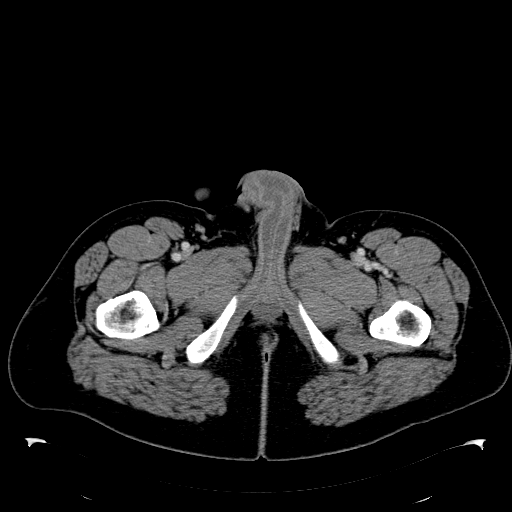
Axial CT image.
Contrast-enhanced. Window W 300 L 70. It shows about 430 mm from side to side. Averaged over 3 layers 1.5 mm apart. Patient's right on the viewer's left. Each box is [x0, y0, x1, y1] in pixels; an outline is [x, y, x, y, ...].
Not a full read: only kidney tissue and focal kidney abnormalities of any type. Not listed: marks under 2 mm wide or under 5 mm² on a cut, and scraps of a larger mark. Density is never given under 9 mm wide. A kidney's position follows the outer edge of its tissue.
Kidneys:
No kidney is on this slice, which lies about 27 cm below the level of the kidneys.